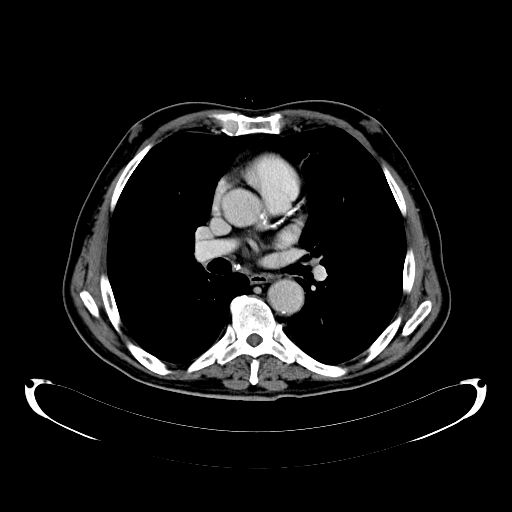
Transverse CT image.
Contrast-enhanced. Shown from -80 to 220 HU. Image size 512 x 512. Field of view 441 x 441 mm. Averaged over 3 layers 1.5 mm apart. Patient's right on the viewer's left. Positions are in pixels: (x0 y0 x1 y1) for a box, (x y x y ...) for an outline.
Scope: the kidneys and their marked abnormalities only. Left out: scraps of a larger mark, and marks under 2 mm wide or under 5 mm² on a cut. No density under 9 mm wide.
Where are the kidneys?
No kidney is on this slice, which lies about 13 cm above the level of the kidneys.
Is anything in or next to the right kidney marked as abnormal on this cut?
No.
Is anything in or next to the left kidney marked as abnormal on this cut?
No.